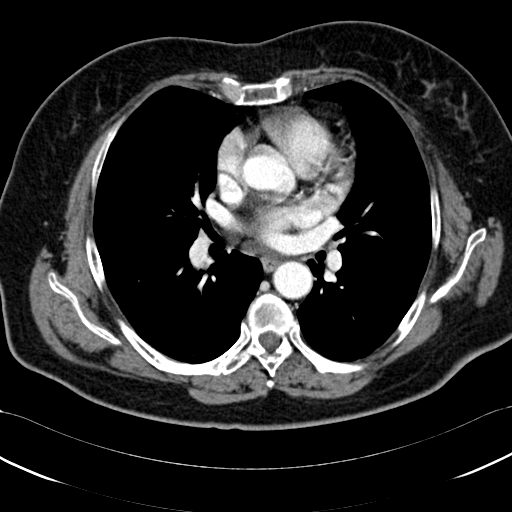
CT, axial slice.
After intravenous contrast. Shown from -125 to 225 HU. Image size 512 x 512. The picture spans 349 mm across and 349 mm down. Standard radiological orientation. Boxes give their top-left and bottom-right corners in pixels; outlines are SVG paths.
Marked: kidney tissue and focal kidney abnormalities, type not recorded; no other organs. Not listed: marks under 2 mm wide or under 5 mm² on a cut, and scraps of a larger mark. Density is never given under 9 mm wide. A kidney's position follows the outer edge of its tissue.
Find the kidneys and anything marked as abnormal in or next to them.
The slice lies above the level of the kidneys, by about 10 cm; no kidney tissue is cut.